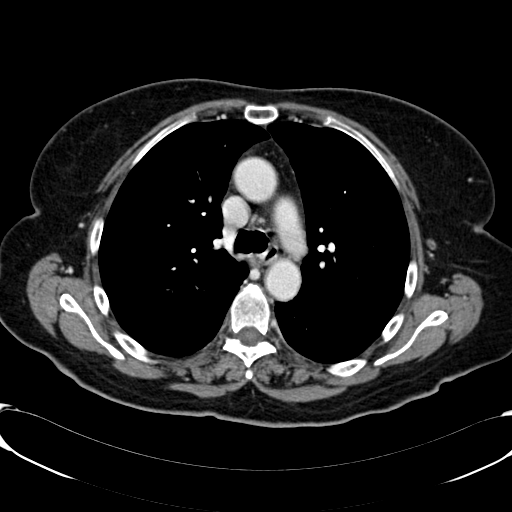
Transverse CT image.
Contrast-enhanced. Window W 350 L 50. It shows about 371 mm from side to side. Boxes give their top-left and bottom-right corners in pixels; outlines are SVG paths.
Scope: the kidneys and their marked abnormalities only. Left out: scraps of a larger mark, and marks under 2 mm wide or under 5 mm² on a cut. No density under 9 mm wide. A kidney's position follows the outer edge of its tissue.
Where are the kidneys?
This slice is roughly 15 cm above the level of the kidneys and shows no kidney.
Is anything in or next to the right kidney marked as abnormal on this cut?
No.
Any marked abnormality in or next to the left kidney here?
No.